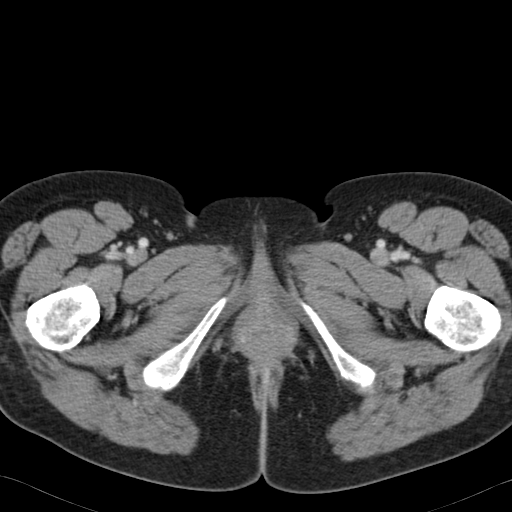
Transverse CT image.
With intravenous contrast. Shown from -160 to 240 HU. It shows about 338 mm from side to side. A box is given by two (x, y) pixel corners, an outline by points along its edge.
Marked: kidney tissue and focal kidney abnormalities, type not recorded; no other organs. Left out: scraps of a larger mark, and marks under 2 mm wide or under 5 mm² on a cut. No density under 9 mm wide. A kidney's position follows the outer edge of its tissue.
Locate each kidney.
The slice lies below the level of the kidneys, by roughly 22 cm; no kidney tissue is cut.
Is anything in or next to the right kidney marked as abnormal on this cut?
No.
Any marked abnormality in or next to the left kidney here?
No.